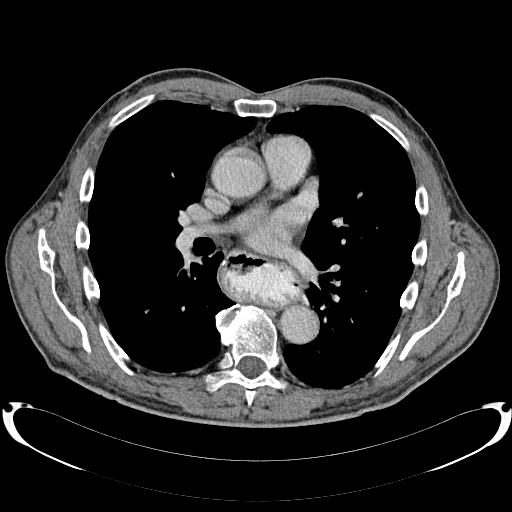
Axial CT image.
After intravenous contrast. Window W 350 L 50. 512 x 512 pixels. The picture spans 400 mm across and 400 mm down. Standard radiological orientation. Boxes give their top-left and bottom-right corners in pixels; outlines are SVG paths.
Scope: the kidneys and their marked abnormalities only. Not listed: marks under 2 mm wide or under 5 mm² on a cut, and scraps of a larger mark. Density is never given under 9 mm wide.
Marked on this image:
This slice is roughly 8 cm above the level of the kidneys and shows no kidney.